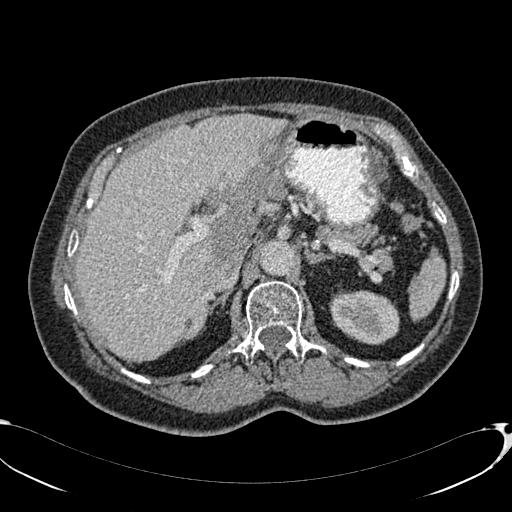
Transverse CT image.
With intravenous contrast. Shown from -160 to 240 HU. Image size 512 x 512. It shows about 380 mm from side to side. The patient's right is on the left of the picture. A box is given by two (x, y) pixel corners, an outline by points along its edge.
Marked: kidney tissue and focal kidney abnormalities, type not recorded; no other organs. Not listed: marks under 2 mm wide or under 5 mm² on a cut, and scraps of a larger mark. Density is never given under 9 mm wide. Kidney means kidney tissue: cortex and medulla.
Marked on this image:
The right kidney is not seen on this cut. Left kidney tissue: outline (361, 293) (371, 293) (374, 295) (383, 296) (394, 307) (400, 318) (400, 330) (396, 336) (378, 345) (370, 345) (367, 343) (360, 342) (357, 339) (354, 339) (349, 334) (343, 331) (333, 321) (332, 306) (340, 296) (344, 294), cut through its upper third.
The left kidney shows no marked focal lesion here.